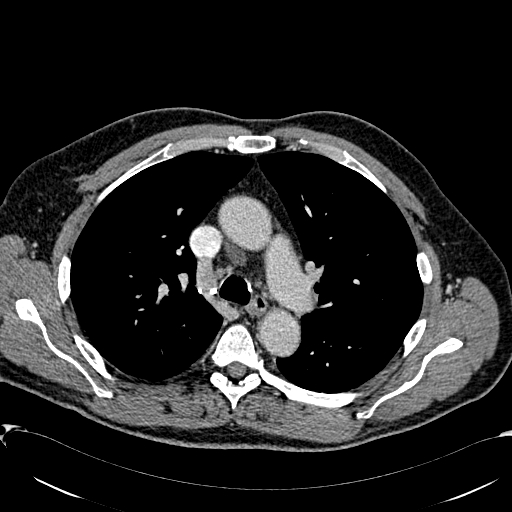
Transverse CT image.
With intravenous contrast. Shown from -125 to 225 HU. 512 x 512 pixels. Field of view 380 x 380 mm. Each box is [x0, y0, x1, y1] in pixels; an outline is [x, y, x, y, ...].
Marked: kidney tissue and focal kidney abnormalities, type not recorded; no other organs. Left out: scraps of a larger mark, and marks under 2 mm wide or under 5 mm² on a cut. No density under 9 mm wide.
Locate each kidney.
No kidney is on this slice, which lies roughly 19 cm above the level of the kidney.
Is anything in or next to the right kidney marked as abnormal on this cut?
No.
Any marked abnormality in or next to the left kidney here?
No.